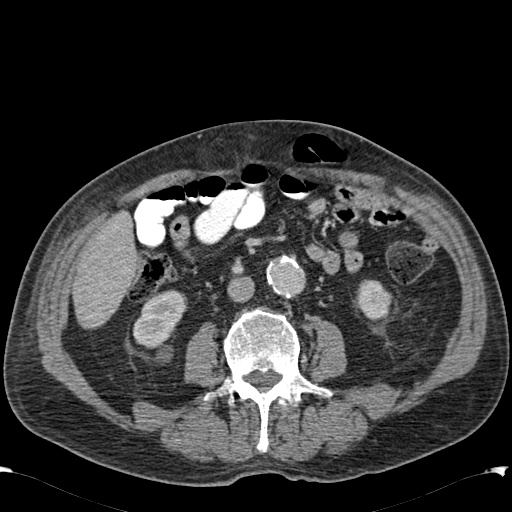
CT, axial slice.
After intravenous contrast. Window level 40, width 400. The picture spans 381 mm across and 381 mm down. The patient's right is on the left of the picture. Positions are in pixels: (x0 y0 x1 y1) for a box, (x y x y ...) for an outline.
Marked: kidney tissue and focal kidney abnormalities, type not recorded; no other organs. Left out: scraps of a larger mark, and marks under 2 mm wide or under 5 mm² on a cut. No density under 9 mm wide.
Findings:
Right kidney (132 289 187 351), at the level of its lower pole. Left kidney tissue: (356 279 393 322), at the level of its lower pole.
The right kidney has a focal abnormality of 13 x 12 mm, posterior part, at (156 345 173 363); mean about 20 HU, close to water in density, hypodense to the adjacent parenchyma (110 HU).
The left kidney shows no marked focal abnormality here.